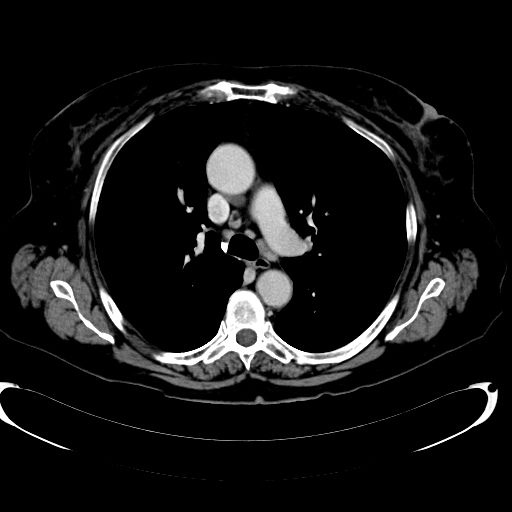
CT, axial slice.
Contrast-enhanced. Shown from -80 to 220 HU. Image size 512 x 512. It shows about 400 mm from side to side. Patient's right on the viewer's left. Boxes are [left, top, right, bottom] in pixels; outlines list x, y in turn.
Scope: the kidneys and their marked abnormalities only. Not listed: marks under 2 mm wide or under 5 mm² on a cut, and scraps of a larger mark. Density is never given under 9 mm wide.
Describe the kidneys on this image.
The slice lies above the level of the kidneys, by about 19 cm; no kidney tissue is cut.